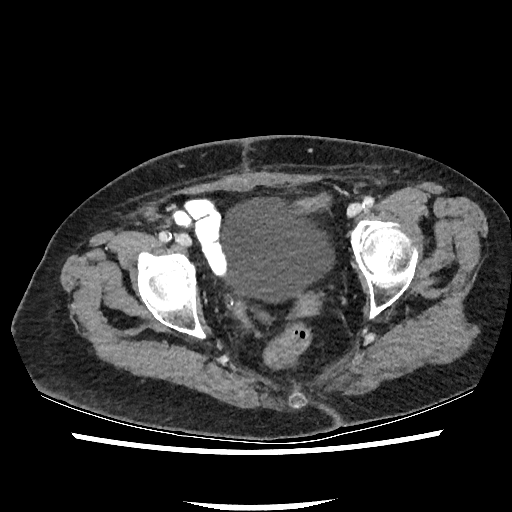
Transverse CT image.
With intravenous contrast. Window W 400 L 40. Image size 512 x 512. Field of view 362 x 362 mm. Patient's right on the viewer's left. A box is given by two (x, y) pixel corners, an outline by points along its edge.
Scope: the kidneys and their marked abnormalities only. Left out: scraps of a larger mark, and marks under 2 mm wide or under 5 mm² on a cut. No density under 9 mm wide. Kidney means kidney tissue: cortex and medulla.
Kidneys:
This slice is roughly 14 cm below the level of the kidneys and shows no kidney.